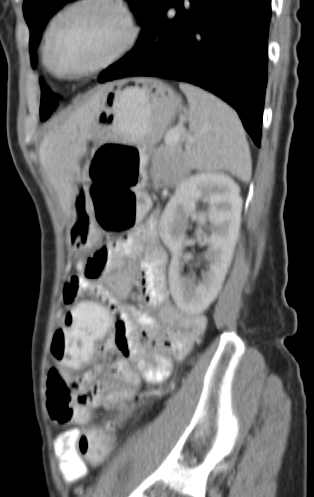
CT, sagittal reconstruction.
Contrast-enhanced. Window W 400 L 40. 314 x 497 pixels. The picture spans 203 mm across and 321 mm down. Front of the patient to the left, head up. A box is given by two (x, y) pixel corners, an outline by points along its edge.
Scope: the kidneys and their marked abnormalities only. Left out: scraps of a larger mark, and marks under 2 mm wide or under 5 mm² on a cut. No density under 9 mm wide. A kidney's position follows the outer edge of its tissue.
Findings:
The left renal parenchyma is at (157, 170)-(244, 318).
No focal abnormality is recorded in the left kidney on this cut.